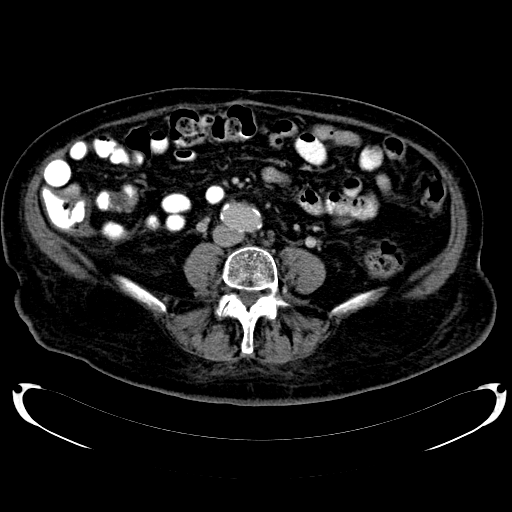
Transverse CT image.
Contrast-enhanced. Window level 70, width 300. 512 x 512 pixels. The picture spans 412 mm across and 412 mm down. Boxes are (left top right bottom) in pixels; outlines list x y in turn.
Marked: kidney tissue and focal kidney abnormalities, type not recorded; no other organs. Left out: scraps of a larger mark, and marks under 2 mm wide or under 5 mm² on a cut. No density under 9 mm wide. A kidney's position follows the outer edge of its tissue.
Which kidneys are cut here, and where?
The slice lies below the level of the kidneys, by less than 3 cm; no kidney tissue is cut.
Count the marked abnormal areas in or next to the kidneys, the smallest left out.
None.